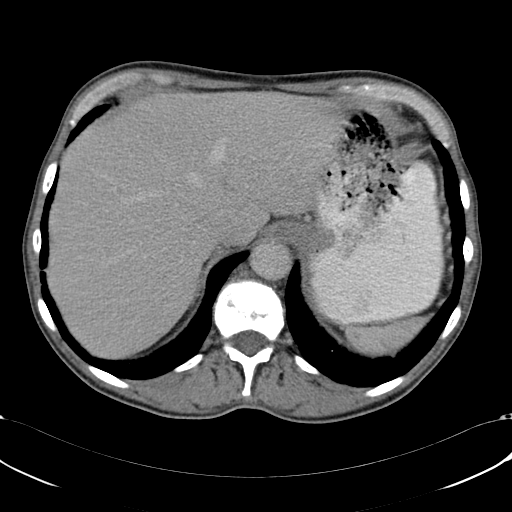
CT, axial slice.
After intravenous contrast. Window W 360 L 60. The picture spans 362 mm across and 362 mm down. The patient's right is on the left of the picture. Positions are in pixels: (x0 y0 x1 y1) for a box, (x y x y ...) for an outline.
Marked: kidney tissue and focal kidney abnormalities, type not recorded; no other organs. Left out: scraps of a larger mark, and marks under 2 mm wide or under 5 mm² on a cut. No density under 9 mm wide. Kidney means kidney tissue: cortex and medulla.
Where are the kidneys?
The slice lies above the level of the kidneys, by less than 3 cm; no kidney tissue is cut.
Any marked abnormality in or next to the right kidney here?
No.
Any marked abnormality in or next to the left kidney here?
No.